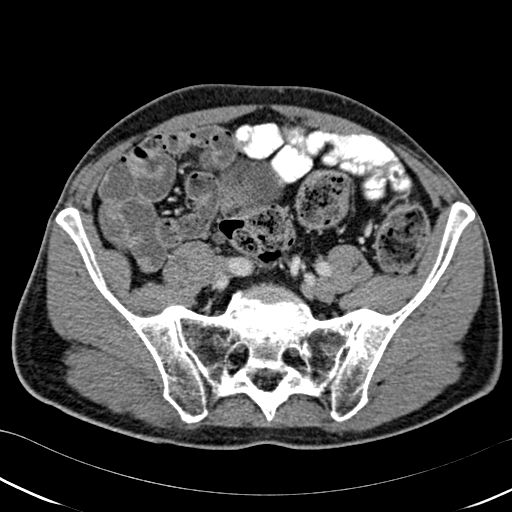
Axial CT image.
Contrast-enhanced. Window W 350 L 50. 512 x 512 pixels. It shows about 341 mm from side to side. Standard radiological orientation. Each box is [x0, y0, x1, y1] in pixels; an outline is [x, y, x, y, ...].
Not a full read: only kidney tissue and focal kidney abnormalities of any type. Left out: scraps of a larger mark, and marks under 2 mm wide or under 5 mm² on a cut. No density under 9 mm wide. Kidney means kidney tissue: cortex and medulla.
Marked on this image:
No kidney is on this slice, which lies about 9 cm below the level of the kidneys.